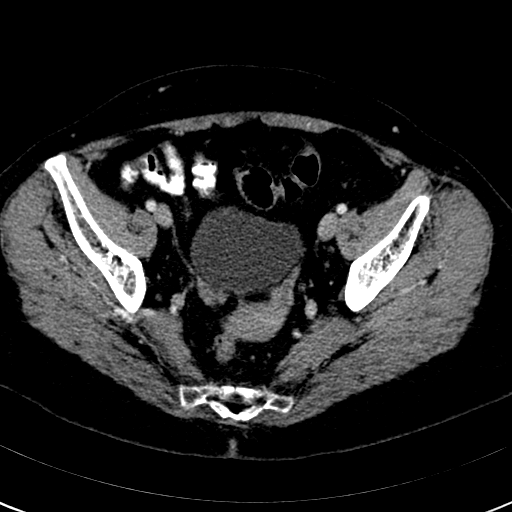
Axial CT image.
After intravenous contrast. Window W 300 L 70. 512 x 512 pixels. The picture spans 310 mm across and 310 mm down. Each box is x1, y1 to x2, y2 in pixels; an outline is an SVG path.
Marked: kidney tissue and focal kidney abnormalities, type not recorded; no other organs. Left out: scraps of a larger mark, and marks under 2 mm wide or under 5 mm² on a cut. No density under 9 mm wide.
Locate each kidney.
No kidney is on this slice, which lies about 15 cm below the level of the kidneys.
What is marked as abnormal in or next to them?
None.